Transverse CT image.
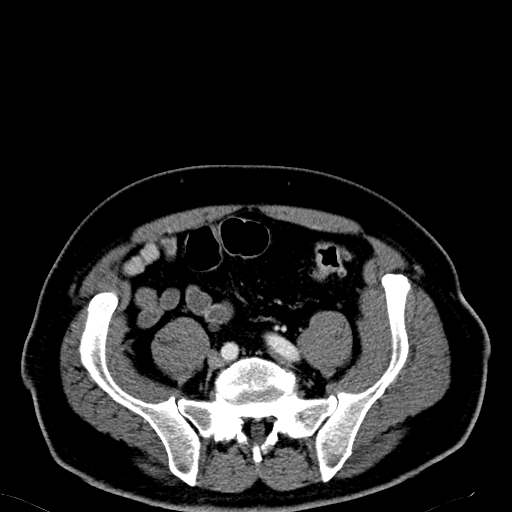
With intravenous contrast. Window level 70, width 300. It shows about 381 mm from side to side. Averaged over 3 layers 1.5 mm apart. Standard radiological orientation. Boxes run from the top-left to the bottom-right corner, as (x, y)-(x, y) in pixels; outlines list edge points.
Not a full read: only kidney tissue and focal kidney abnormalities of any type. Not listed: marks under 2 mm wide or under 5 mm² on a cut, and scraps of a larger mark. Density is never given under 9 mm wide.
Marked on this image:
No kidney is on this slice, which lies roughly 9 cm below the level of the kidneys.